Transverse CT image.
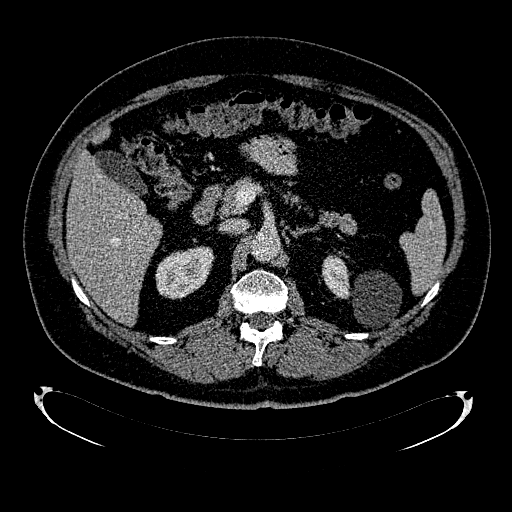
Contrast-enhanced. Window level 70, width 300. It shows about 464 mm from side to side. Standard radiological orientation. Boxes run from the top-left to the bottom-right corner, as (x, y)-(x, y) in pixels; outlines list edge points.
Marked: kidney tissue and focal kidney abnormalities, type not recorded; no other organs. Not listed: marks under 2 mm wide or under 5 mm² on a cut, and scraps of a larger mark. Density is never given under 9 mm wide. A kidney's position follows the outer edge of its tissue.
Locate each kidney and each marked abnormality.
The right renal parenchyma is at (154, 246)-(216, 301), at the level of its upper pole. Left kidney tissue: (320, 253)-(352, 302).
Focal abnormality of the left kidney, posterolateral part, 52 x 44 mm, outline (372, 271) (381, 271) (390, 276) (394, 279) (402, 292) (399, 312) (394, 317) (395, 319) (391, 322) (386, 323) (380, 328) (373, 329) (369, 326) (365, 327) (363, 324) (358, 322) (354, 315) (354, 308) (352, 302) (353, 291) (355, 288) (354, 284) (356, 279) (359, 275); average density 0 HU, near water density.
No focal abnormality is marked in the right kidney on this image.